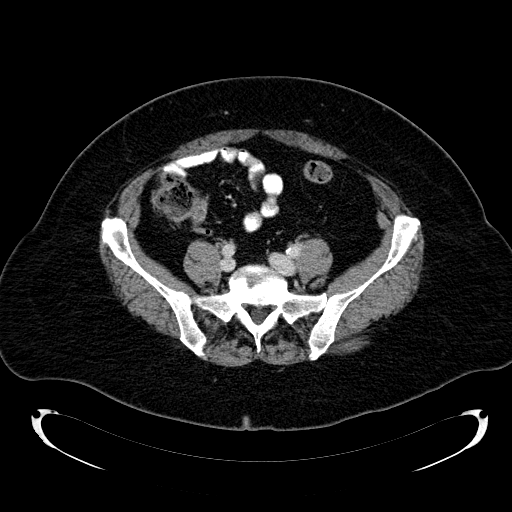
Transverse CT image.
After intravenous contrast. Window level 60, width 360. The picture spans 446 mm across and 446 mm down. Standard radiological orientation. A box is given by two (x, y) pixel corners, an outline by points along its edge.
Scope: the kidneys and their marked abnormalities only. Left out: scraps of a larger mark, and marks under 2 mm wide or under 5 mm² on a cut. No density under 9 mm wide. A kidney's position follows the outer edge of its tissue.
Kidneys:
No kidney is on this slice, which lies about 6 cm below the level of the kidneys.